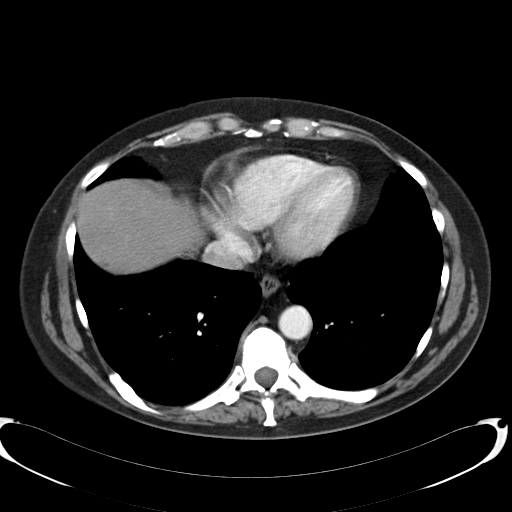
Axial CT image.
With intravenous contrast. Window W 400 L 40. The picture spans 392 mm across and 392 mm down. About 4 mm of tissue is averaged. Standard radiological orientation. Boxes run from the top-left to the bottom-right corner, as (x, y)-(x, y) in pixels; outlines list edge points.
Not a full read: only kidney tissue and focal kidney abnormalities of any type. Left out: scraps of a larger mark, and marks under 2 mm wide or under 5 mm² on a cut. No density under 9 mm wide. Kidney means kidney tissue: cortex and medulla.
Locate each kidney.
No kidney is on this slice, which lies about 9 cm above the level of the kidneys.
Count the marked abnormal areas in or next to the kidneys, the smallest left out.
None.